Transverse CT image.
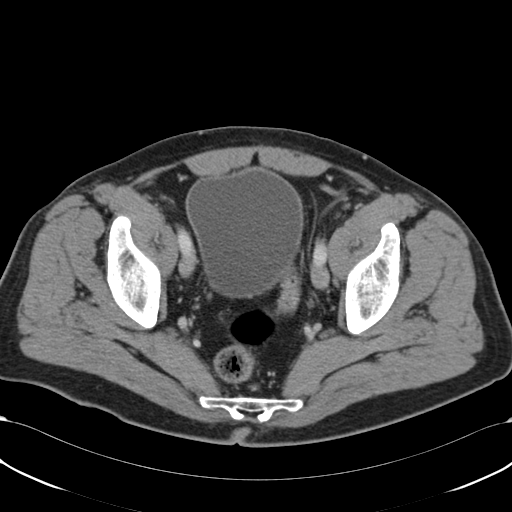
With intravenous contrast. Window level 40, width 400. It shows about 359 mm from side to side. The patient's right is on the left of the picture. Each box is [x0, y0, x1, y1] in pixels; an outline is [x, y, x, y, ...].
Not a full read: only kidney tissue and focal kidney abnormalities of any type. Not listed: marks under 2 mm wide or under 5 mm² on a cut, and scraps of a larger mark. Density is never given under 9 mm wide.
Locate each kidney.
The slice lies below the level of the kidneys, by about 12 cm; no kidney tissue is cut.
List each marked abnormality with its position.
None.